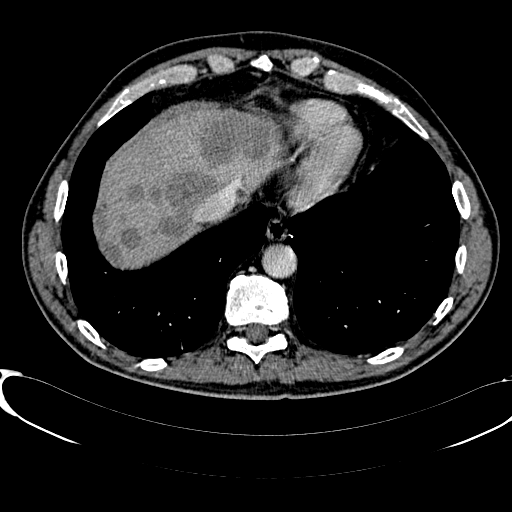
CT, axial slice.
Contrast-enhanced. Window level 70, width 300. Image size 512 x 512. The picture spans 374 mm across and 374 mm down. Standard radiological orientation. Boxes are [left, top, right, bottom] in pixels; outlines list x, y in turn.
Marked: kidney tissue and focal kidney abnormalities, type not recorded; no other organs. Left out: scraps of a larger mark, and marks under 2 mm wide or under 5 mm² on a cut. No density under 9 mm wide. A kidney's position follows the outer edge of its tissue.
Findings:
No kidney is on this slice, which lies roughly 5 cm above the level of the kidneys.